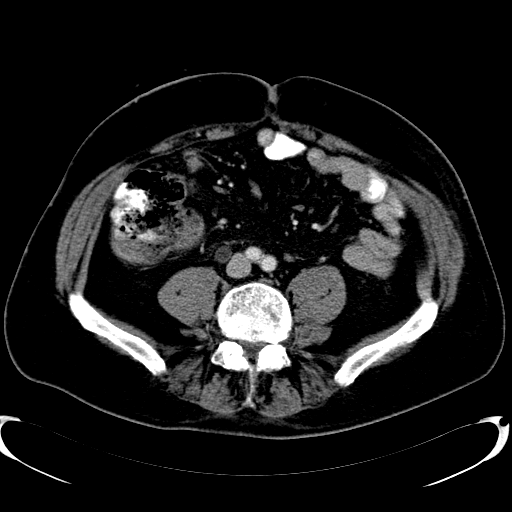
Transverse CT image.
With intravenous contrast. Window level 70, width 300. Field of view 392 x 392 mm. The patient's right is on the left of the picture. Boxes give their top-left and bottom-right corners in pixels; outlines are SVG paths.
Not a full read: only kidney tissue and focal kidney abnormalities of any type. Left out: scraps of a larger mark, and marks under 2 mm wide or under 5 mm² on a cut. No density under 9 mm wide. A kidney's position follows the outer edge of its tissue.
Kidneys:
No kidney is on this slice, which lies less than 3 cm below the level of the kidneys.